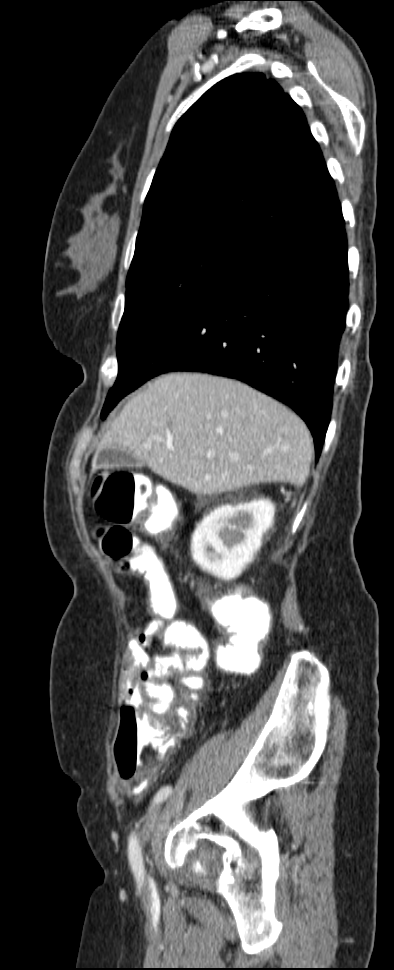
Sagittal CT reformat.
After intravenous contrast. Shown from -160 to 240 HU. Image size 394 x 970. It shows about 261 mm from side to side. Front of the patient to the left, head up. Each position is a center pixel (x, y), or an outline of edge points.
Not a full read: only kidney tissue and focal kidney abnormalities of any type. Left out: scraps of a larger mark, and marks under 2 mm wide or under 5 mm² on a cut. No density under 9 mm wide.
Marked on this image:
Right kidney tissue: outline (256, 498) (263, 498) (269, 501) (275, 508) (272, 514) (271, 523) (263, 533) (262, 541) (256, 550) (256, 554) (232, 580) (224, 580) (213, 573) (204, 573) (200, 571) (193, 555) (192, 544) (192, 533) (198, 524) (202, 519) (211, 513) (213, 508) (219, 505) (242, 505).
No focal abnormality is recorded in the right kidney on this cut.